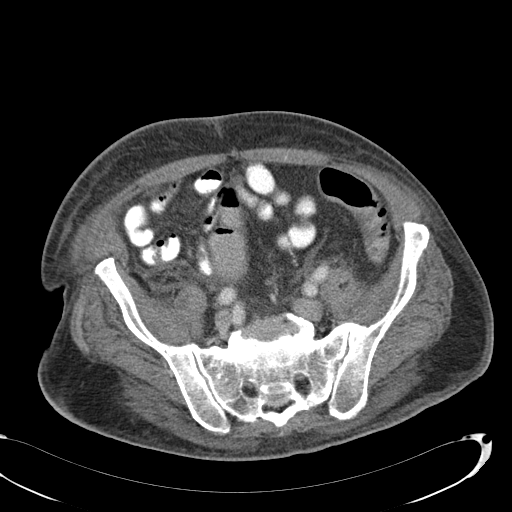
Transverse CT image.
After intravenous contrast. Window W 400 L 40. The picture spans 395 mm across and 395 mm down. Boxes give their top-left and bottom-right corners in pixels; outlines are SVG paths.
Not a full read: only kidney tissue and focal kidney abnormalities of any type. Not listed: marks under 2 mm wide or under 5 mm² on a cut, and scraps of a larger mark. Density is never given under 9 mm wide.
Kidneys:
This slice is about 4 cm below the level of the kidneys and shows no kidney.